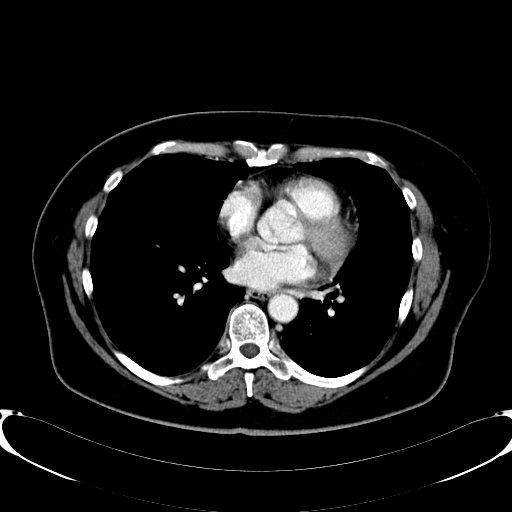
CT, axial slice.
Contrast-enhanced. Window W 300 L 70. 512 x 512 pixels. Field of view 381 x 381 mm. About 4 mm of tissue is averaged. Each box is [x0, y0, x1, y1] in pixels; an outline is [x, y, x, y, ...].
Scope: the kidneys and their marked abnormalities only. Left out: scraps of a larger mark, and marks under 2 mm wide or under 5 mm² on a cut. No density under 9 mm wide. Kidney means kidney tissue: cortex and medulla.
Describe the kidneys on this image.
The slice lies above the level of the kidneys, by roughly 12 cm; no kidney tissue is cut.